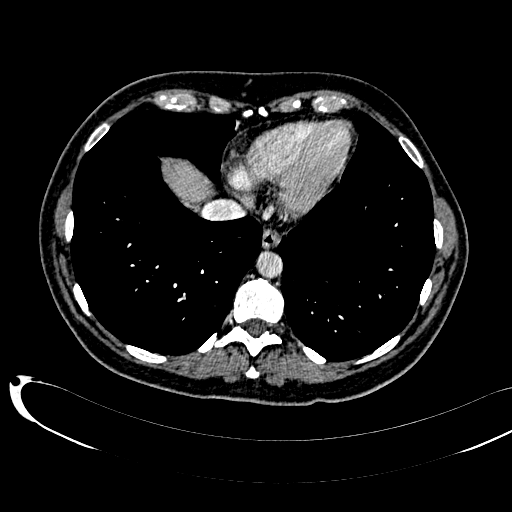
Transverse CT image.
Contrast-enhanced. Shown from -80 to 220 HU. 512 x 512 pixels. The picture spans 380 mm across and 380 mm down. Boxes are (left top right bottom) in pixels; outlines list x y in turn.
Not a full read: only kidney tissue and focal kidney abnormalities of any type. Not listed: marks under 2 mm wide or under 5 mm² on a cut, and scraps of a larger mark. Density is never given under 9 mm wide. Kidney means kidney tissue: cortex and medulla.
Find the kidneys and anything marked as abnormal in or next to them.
The slice lies above the level of the kidneys, by roughly 5 cm; no kidney tissue is cut.